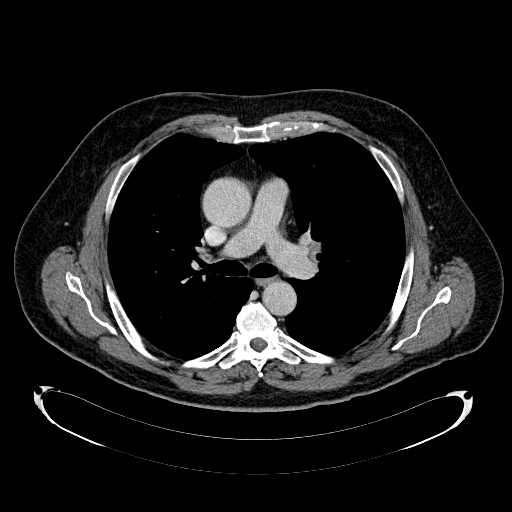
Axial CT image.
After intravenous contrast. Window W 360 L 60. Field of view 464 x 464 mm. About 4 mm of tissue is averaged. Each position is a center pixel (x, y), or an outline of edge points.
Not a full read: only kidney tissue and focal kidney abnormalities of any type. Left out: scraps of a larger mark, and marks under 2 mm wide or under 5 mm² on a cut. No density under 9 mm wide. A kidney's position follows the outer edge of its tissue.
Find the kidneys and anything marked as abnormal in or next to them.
No kidney is on this slice, which lies about 17 cm above the level of the kidneys.